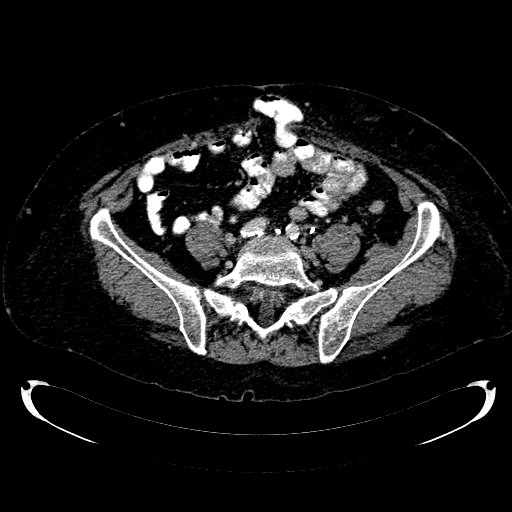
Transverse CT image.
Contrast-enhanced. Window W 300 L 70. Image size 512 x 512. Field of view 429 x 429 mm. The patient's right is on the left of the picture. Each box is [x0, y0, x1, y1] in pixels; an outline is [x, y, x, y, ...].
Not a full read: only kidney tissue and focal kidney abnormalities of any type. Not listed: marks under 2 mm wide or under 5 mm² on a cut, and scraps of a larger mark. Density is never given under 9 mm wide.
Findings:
No kidney is on this slice, which lies about 6 cm below the level of the kidney.